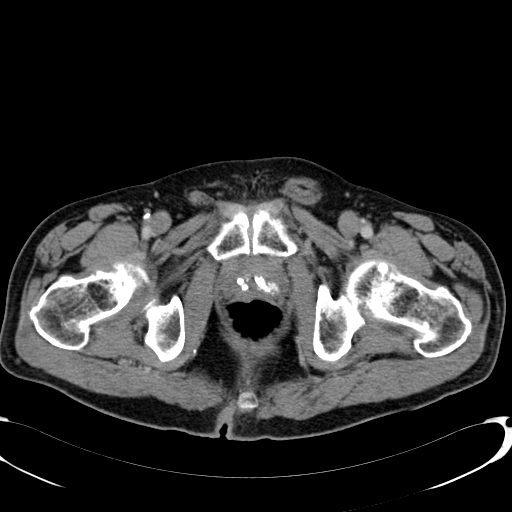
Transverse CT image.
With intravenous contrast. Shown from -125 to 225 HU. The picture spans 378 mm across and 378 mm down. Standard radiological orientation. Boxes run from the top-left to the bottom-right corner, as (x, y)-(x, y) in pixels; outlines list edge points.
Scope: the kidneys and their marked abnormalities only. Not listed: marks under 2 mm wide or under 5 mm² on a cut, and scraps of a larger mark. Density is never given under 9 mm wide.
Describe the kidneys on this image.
The slice lies below the level of the kidneys, by about 16 cm; no kidney tissue is cut.